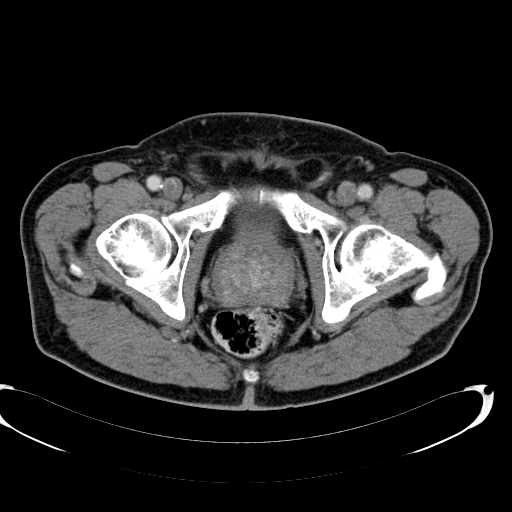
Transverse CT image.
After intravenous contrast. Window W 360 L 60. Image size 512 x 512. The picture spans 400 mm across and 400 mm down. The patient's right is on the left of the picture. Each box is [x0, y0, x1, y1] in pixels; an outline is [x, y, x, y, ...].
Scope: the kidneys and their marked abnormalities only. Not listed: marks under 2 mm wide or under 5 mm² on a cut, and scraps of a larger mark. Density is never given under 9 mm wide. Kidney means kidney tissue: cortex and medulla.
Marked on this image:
The slice lies below the level of the kidney, by roughly 18 cm; no kidney tissue is cut.